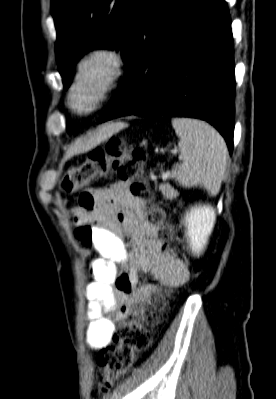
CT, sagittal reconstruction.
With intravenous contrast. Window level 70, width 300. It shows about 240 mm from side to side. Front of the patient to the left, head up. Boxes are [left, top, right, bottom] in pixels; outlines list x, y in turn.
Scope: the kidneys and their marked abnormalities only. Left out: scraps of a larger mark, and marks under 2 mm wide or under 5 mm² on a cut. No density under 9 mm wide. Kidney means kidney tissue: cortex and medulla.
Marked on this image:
Left kidney [181, 203, 218, 255].
No lesion is recorded in the left kidney on this cut.